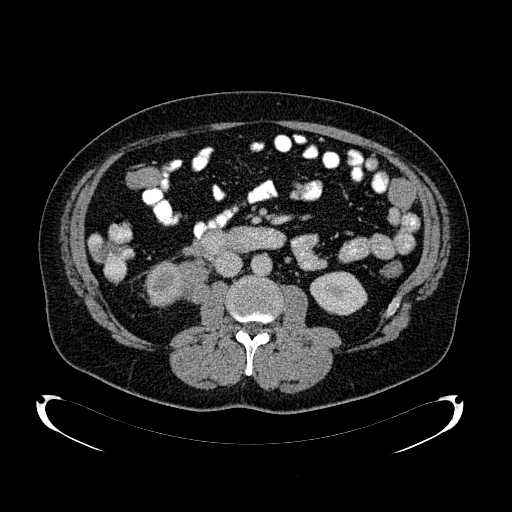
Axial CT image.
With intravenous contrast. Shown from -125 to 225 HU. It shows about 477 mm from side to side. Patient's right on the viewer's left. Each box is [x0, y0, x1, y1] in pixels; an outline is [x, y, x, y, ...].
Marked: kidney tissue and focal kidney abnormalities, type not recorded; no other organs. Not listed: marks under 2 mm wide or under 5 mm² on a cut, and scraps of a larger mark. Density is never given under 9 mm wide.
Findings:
Right kidney tissue: in two parts, outline [164, 262, 172, 262, 177, 265, 185, 263, 183, 267, 183, 276, 181, 279, 183, 288, 186, 291, 185, 294, 192, 302, 181, 297, 169, 305, 159, 306, 153, 304, 150, 301, 146, 294, 147, 277, 153, 268] and [199, 282, 211, 303], cut through its lower pole. Left kidney tissue: outline [336, 272, 346, 272, 350, 274, 363, 288, 367, 294, 367, 303, 364, 307, 347, 315, 338, 315, 327, 311, 317, 302, 317, 300, 314, 298, 310, 291, 312, 282, 326, 274], cut through its lower pole.
[{"finding": "lesion", "kidney": "right", "site": "medial part", "size": "3.9 x 2.2 cm", "density": "mean about 60 HU, similar to the adjacent parenchyma (75 HU)", "location": "[180, 260, 207, 303]"}]
The left kidney shows no marked lesion here.